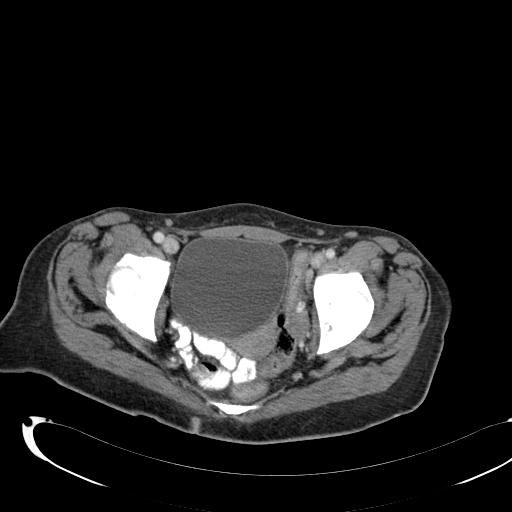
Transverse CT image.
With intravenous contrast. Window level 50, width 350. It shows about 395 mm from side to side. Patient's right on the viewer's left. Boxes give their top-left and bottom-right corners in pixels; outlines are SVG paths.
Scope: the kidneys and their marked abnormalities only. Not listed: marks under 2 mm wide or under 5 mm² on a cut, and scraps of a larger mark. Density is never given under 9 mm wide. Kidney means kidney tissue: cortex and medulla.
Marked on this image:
This slice is about 12 cm below the level of the kidneys and shows no kidney.